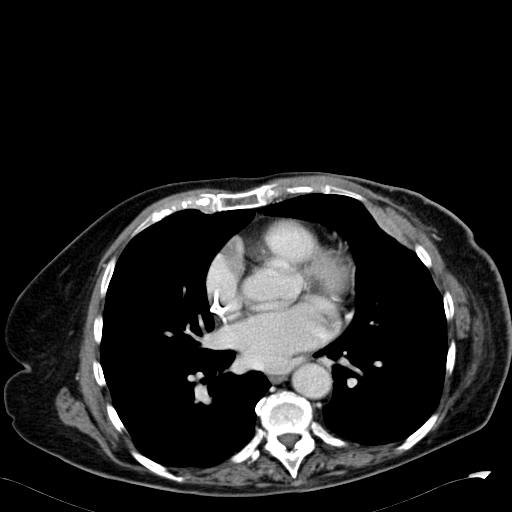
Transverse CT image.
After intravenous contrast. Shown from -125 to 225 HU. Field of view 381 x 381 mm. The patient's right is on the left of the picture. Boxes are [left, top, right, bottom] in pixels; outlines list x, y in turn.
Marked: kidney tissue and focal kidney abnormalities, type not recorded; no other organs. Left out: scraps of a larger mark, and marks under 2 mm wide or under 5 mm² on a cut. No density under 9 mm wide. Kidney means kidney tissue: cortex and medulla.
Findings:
This slice is about 8 cm above the level of the kidneys and shows no kidney.